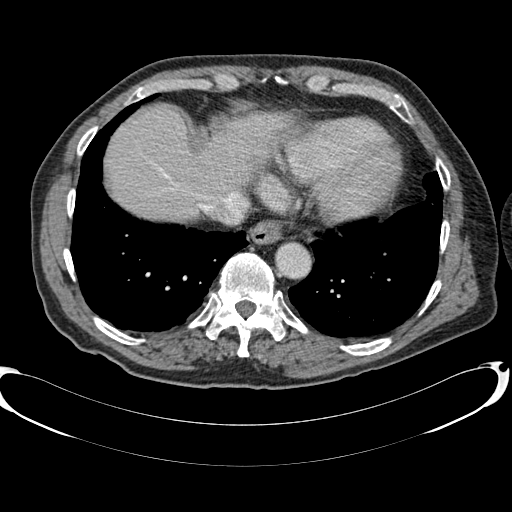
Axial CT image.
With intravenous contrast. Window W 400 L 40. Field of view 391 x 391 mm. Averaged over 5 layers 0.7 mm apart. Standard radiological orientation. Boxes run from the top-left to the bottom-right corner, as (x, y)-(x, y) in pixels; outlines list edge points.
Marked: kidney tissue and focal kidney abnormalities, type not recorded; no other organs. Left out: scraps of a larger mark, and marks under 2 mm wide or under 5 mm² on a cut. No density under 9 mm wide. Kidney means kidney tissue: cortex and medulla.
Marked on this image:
This slice is roughly 6 cm above the level of the kidneys and shows no kidney.